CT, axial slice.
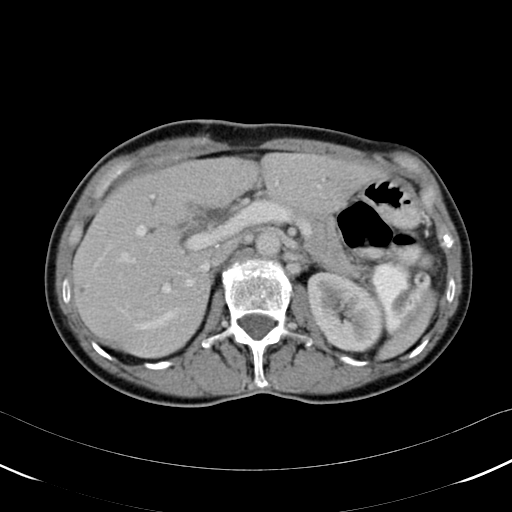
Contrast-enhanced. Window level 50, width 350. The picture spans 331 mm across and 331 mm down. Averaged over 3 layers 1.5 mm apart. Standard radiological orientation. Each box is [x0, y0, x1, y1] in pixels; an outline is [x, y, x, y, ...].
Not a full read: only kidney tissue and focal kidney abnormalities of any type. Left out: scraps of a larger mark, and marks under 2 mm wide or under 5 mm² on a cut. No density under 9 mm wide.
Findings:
The right kidney is not seen on this cut. The left renal parenchyma is at [306, 270, 383, 353]; the slice crosses its upper pole.
No abnormality is recorded in the left kidney on this cut.